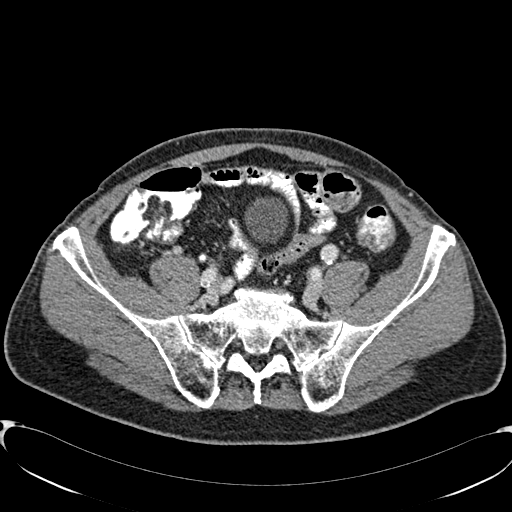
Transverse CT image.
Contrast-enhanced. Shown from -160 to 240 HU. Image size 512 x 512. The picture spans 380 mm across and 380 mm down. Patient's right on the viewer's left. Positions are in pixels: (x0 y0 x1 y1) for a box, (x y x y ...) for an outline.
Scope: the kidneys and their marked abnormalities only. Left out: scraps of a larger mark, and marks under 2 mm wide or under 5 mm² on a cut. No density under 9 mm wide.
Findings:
This slice is roughly 9 cm below the level of the kidney and shows no kidney.